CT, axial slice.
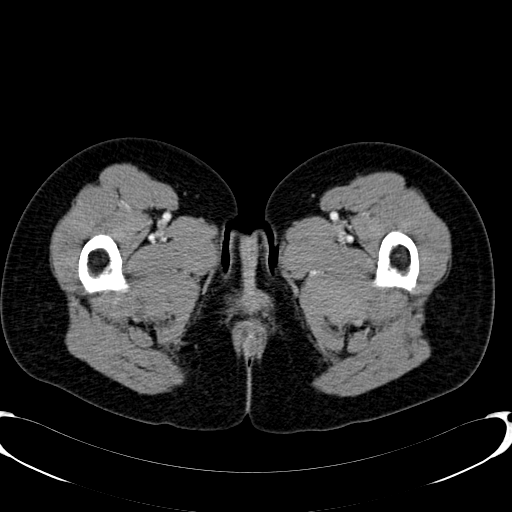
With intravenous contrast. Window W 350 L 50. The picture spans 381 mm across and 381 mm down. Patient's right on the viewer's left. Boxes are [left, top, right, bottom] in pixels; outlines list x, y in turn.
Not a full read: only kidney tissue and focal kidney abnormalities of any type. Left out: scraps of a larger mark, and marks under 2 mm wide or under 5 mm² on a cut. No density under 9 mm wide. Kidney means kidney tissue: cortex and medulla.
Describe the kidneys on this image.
No kidney is on this slice, which lies roughly 26 cm below the level of the kidneys.